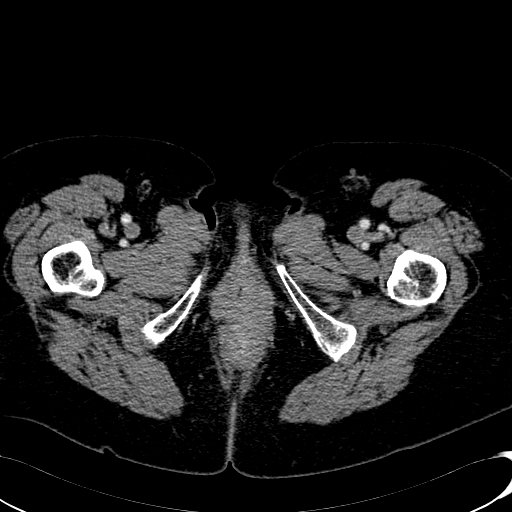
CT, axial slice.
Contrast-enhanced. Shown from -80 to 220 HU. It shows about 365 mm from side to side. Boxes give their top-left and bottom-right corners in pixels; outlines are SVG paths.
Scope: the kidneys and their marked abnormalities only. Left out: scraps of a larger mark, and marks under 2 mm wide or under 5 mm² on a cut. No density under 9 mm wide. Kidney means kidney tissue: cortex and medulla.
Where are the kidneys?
No kidney is on this slice, which lies roughly 19 cm below the level of the kidneys.
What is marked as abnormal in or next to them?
None.